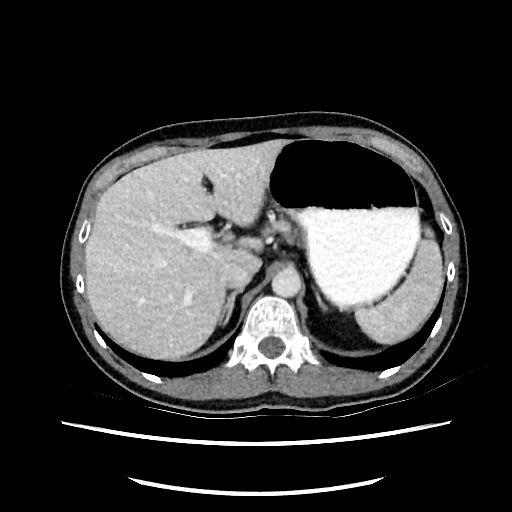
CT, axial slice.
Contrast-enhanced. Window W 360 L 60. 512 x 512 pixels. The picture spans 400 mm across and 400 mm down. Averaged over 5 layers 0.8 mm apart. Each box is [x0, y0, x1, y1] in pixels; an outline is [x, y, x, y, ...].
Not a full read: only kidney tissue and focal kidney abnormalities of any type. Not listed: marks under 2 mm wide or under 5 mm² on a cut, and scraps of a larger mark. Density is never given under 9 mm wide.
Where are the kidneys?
This slice is less than 3 cm above the level of the kidneys and shows no kidney.
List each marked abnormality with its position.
None.